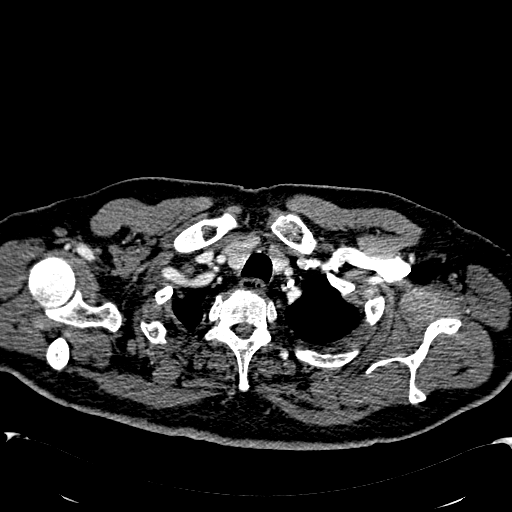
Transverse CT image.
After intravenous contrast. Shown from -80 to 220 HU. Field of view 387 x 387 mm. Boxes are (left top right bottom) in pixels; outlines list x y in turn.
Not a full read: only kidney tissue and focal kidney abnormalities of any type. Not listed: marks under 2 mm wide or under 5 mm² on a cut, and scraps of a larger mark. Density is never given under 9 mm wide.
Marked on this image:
No kidney is on this slice, which lies roughly 24 cm above the level of the kidneys.